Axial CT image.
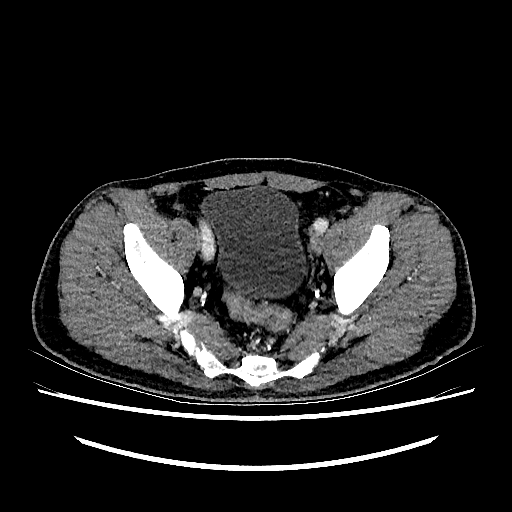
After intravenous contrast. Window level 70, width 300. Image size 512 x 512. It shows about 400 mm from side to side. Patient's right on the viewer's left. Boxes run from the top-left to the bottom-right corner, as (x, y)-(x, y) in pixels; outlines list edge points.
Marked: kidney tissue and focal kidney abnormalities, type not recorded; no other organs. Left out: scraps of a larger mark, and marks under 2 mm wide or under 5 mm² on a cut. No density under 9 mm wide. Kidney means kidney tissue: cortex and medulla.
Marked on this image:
No kidney is on this slice, which lies roughly 12 cm below the level of the kidneys.